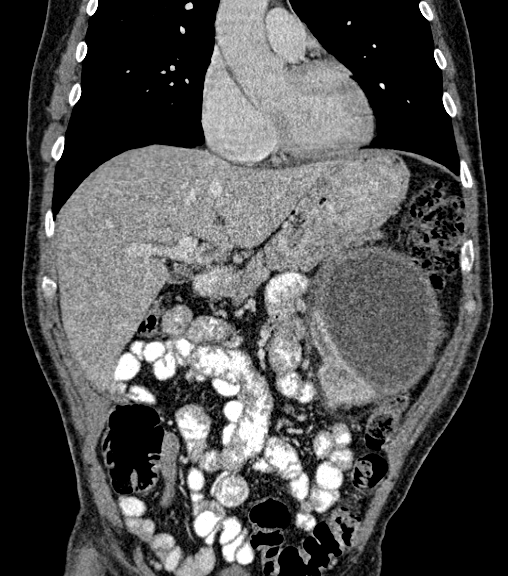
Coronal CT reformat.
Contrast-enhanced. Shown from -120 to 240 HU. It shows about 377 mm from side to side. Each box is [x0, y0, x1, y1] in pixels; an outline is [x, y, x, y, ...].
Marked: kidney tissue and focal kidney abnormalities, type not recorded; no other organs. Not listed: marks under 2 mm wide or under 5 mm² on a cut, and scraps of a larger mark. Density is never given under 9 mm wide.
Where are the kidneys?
No right kidney on this image. Left kidney tissue: outline [312, 281, 315, 283, 318, 295, 316, 314, 321, 324, 331, 335, 333, 345, 343, 363, 358, 377, 375, 388, 393, 393, 376, 399, 352, 402, 337, 402, 326, 395, 323, 390, 321, 382, 318, 350, 309, 329, 311, 315].
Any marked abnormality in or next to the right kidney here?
No.
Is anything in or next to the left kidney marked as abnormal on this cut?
Yes. 110 mm lesion of the left kidney, outline [363, 248, 388, 249, 413, 264, 428, 282, 435, 296, 437, 307, 439, 310, 439, 315, 436, 321, 436, 327, 434, 330, 433, 340, 433, 348, 436, 356, 425, 365, 421, 375, 416, 380, 414, 385, 398, 392, 387, 392, 378, 390, 358, 378, 343, 365, 341, 359, 333, 346, 330, 335, 320, 324, 316, 315, 318, 296, 315, 284, 313, 282, 315, 276, 326, 264, 339, 256]; average density 20 HU, hypodense to the adjacent parenchyma (80 HU).